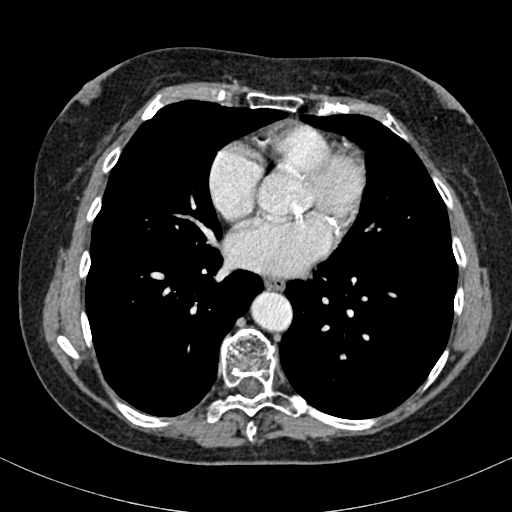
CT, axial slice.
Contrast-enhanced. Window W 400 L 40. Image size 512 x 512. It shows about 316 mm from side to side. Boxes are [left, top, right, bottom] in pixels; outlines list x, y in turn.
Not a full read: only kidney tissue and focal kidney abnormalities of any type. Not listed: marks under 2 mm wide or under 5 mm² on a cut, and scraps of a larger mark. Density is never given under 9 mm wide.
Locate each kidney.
This slice is roughly 5 cm above the level of the kidneys and shows no kidney.
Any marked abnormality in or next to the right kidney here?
No.
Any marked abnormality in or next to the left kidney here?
No.